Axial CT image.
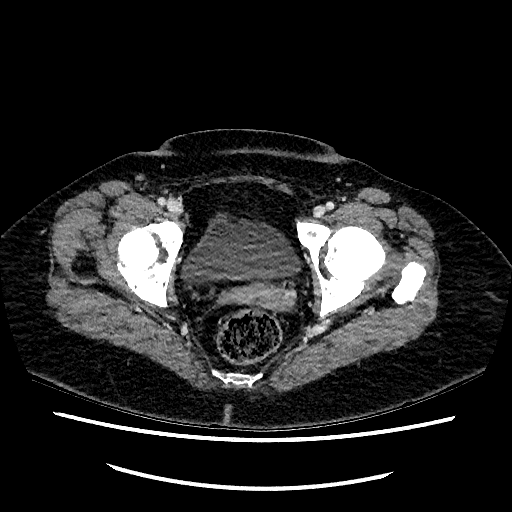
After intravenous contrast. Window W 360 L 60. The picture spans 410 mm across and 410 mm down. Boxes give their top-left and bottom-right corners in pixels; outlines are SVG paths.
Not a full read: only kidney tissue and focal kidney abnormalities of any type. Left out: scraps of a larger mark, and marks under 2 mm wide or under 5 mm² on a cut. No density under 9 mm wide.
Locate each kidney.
This slice is roughly 12 cm below the level of the kidneys and shows no kidney.
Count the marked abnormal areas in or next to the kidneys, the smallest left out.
None.